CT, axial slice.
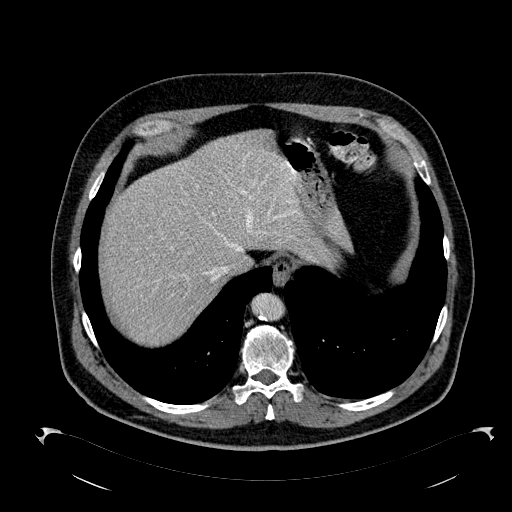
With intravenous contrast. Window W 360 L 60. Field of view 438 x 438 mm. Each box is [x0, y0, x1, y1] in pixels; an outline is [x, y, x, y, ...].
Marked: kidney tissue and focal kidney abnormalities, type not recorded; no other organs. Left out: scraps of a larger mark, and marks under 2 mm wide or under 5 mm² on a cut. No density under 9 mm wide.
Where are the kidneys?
No kidney is on this slice, which lies roughly 6 cm above the level of the kidneys.
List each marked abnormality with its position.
None.